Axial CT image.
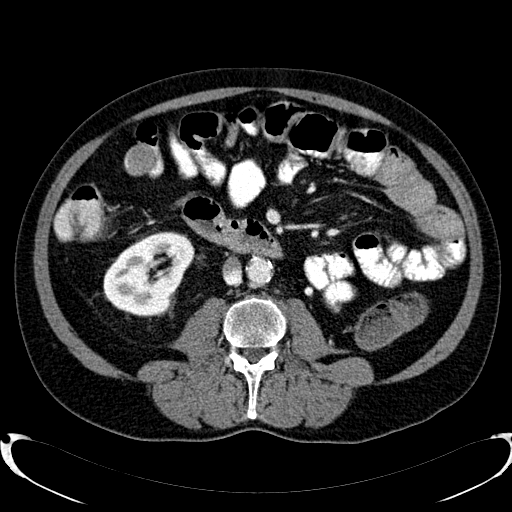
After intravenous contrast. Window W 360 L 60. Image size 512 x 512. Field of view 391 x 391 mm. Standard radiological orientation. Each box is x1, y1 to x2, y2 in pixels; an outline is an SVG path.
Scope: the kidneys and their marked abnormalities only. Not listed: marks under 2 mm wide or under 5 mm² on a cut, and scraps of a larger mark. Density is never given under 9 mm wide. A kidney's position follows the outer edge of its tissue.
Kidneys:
Right kidney x1=101 y1=231 x2=196 y2=318. The left renal fossa holds no kidney.
Lesion of the right kidney, posteromedial part, 8 by 6 mm, at x1=167 y1=293 x2=178 y2=305.